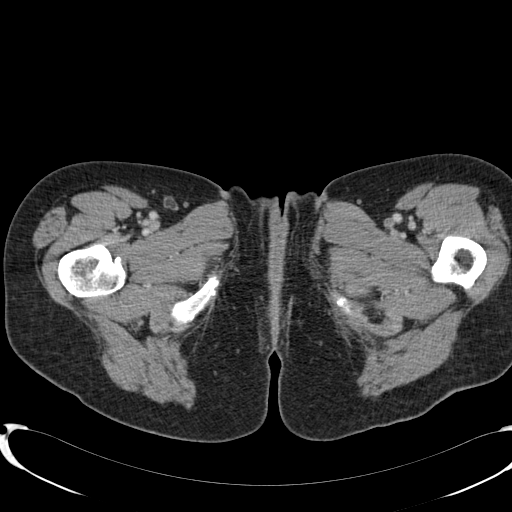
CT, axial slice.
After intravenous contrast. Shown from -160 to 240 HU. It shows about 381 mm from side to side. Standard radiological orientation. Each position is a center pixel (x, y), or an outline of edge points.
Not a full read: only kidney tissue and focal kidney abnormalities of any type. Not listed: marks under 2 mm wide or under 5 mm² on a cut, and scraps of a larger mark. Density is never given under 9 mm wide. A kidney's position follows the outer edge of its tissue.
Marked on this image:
No kidney is on this slice, which lies roughly 22 cm below the level of the kidneys.